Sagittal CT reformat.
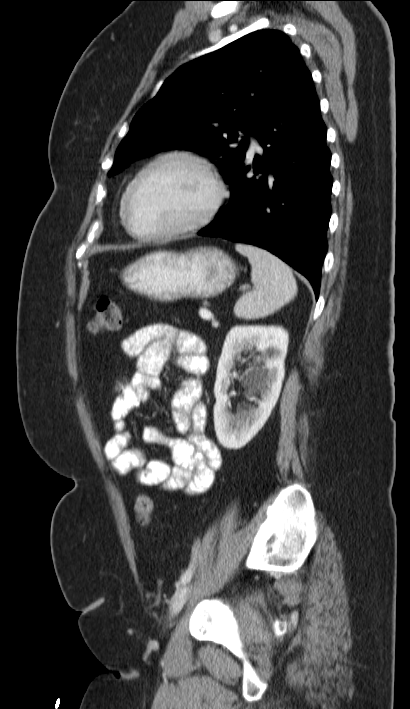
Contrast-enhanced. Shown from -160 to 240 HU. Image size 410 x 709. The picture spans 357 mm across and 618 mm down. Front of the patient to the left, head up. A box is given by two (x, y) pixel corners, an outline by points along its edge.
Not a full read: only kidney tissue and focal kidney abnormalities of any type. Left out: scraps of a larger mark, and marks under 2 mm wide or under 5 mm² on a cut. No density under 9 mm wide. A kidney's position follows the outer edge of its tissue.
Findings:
The left renal parenchyma is at (211, 323)-(290, 451).
Area marked in the left renal sinus, at (241, 367)-(266, 397); possibly part of the collecting system rather than a lesion; average density 10 HU, close to water in density, lower than the kidney tissue beside it (about 70 HU). The left kidney has an abnormality of 1.4 x 1.1 cm, posterior part, at (264, 346)-(282, 360); mean about 30 HU, hypodense to the adjacent parenchyma (165 HU).
Impression: two marked areas on this image.